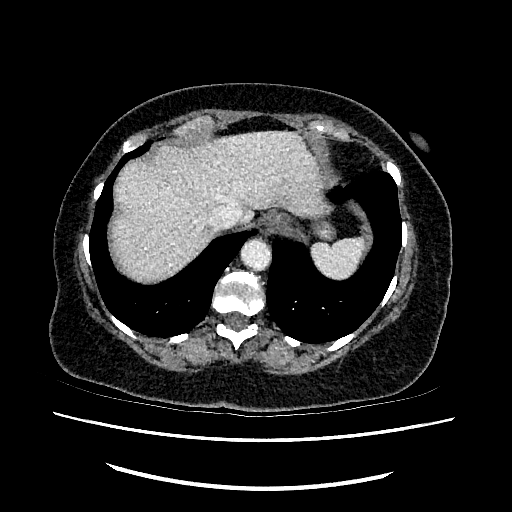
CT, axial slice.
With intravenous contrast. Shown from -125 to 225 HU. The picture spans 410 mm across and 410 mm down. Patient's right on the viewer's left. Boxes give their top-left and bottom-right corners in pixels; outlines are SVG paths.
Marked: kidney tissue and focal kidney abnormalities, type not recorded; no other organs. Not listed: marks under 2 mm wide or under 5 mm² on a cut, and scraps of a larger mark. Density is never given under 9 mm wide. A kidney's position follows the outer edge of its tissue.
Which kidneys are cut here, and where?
The slice lies above the level of the kidneys, by roughly 3 cm; no kidney tissue is cut.
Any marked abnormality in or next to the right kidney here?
No.
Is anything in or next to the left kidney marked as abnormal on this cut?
No.